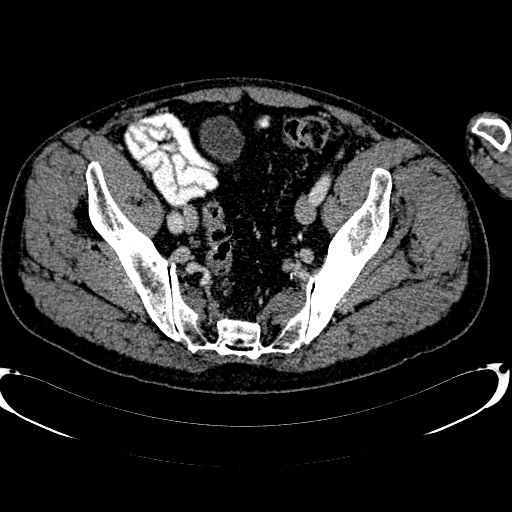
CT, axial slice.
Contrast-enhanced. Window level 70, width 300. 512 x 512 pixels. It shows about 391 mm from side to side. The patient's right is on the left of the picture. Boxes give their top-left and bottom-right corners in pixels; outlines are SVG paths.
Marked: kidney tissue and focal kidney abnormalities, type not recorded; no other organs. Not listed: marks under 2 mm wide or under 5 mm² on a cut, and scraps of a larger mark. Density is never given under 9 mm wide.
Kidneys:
The slice lies below the level of the kidneys, by roughly 11 cm; no kidney tissue is cut.